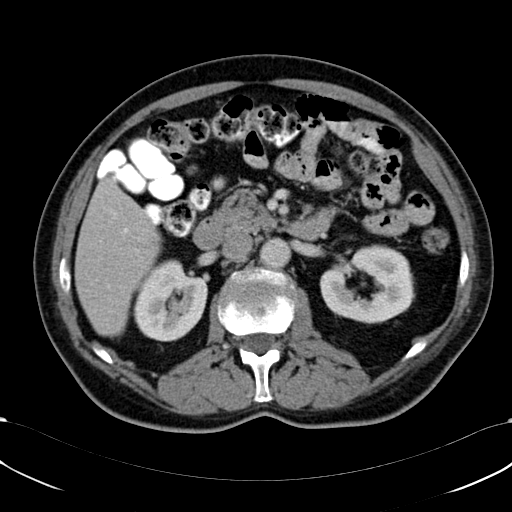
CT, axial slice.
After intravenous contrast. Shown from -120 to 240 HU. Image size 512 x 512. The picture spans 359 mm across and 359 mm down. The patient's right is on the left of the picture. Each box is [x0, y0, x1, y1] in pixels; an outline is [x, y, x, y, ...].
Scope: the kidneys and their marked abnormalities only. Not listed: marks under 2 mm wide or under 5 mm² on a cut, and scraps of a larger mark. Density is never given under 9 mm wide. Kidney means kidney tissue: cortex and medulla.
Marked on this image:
The right renal parenchyma is at [133, 259, 210, 343], cut through its upper pole. Left kidney tissue: [318, 245, 416, 324].
No focal abnormality is marked in either kidney on this image.